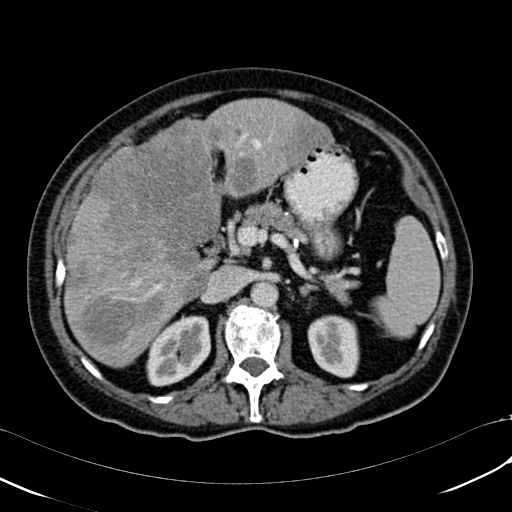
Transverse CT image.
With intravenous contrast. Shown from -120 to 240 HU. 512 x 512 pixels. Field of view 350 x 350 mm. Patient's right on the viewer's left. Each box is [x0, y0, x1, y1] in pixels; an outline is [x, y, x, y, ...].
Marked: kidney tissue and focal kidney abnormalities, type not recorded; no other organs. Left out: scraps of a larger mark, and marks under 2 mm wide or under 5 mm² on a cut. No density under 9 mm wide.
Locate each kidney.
Right kidney [144, 314, 213, 388], cut through its upper pole. Left kidney tissue: [306, 314, 361, 380]; the slice crosses its upper pole.
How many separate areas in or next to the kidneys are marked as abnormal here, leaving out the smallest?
None.
No focal abnormality is recorded in either kidney on this cut.